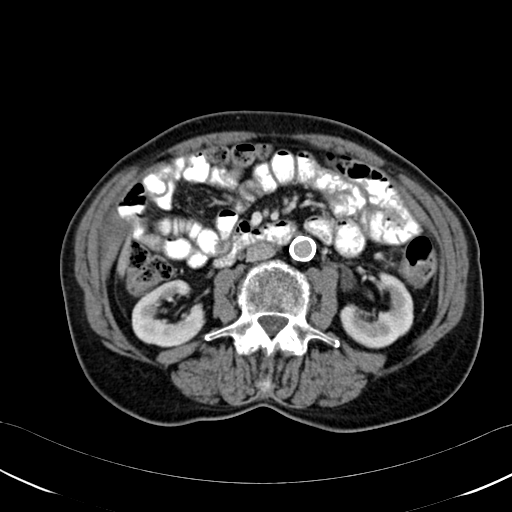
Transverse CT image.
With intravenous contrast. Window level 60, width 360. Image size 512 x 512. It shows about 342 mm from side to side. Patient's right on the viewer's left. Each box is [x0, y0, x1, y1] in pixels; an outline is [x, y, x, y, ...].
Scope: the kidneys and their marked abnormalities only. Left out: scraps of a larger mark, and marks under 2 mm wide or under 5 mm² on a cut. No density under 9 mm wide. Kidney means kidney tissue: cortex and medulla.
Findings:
Right kidney tissue: [129, 279, 206, 349]. The left renal parenchyma is at [338, 272, 415, 349]; the slice crosses its interpolar region.
No focal abnormality is marked in either kidney on this image.